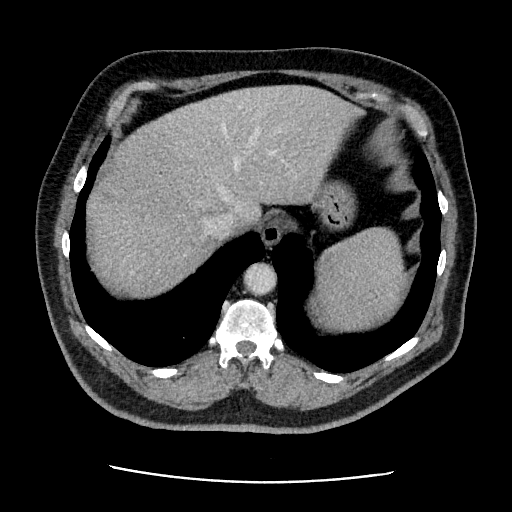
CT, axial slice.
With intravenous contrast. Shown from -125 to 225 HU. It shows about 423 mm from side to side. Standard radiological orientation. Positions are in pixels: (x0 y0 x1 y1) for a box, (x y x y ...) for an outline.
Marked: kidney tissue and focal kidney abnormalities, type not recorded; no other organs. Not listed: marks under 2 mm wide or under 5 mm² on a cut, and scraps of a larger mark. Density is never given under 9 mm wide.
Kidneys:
This slice is roughly 3 cm above the level of the kidneys and shows no kidney.